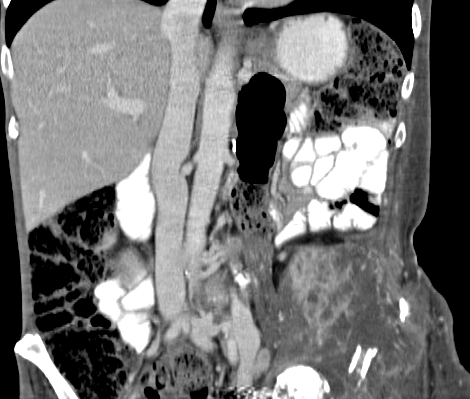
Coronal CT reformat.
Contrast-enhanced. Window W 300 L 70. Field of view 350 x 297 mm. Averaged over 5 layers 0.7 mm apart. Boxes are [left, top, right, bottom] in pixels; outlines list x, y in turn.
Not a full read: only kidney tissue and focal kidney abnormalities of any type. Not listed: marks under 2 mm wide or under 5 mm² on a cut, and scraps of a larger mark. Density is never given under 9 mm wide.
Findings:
Right kidney [116, 250, 141, 274]. No left kidney on this image.
The right kidney shows no marked focal abnormality here.